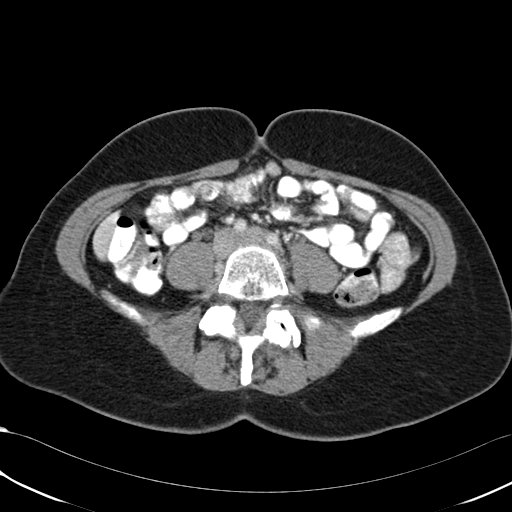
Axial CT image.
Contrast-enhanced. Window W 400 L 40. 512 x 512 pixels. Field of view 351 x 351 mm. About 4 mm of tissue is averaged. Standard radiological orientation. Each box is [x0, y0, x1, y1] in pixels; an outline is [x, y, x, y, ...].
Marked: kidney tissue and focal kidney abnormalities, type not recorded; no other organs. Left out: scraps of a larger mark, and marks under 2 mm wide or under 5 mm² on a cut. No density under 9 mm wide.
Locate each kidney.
This slice is about 3 cm below the level of the kidneys and shows no kidney.
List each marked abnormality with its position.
None.